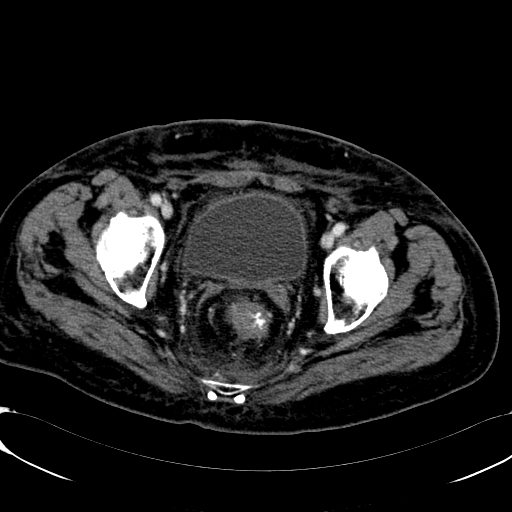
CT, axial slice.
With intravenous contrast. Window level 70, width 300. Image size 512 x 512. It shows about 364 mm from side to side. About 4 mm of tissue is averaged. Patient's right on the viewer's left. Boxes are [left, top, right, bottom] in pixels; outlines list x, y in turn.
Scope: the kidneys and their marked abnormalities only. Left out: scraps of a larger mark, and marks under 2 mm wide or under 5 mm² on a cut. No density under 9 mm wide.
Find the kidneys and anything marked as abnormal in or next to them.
This slice is roughly 13 cm below the level of the kidneys and shows no kidney.